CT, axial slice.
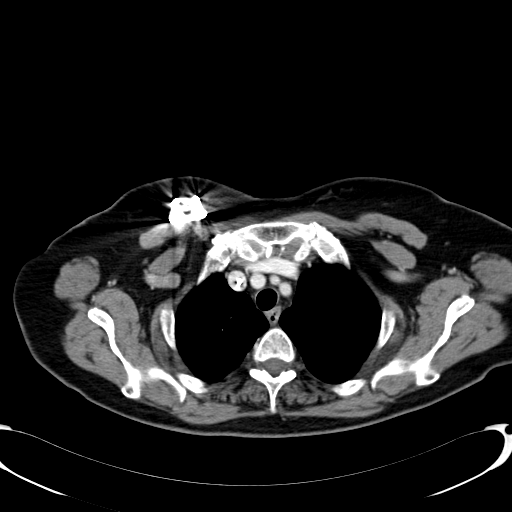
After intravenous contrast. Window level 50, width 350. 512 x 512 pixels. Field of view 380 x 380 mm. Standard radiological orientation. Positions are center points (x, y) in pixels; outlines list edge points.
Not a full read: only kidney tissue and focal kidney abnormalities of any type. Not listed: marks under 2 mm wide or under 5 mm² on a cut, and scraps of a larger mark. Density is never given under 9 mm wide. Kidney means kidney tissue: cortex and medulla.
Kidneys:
The slice lies above the level of the kidneys, by about 22 cm; no kidney tissue is cut.